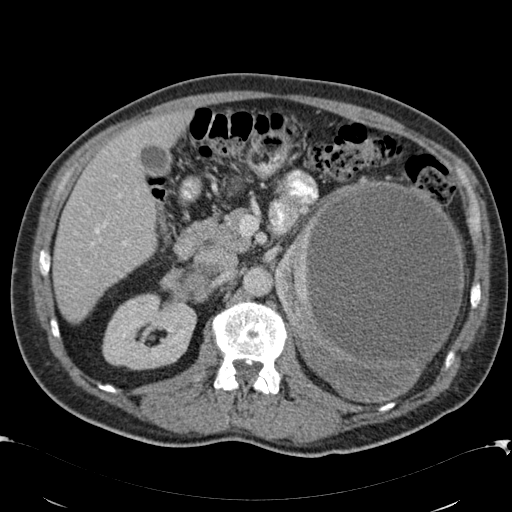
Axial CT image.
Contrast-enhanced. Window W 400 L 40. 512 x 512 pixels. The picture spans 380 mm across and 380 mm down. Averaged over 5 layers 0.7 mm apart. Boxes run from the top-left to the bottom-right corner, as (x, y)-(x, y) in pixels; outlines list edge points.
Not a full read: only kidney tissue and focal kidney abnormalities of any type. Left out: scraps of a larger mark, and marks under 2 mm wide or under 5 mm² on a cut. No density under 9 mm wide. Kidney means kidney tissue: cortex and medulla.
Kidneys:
Right kidney tissue: outline (144, 295) (156, 296) (158, 298) (158, 308) (162, 311) (168, 309) (175, 303) (185, 304) (192, 308) (197, 315) (197, 323) (195, 331) (193, 332) (191, 340) (189, 341) (187, 346) (187, 350) (186, 349) (180, 357) (166, 365) (147, 368) (146, 370) (132, 369) (126, 364) (110, 363) (104, 355) (103, 343) (112, 316) (125, 303) (139, 296). Left kidney tissue: outline (322, 203) (323, 205) (307, 238) (306, 275) (307, 292) (310, 307) (316, 322) (325, 336) (338, 349) (348, 354) (374, 360) (390, 360) (415, 357) (425, 354) (439, 347) (428, 367) (416, 380) (412, 387) (405, 394) (397, 399) (385, 401) (382, 403) (362, 403) (354, 399) (345, 397) (341, 393) (344, 393) (344, 392) (309, 371) (304, 366) (300, 358) (297, 346) (291, 334) (286, 314) (278, 298) (275, 282) (275, 270) (293, 244) (305, 219) (317, 205).
[{"finding": "lesion", "kidney": "left", "size": "138 by 125 mm", "density": "mean about 15 HU, near water density, lower than the kidney tissue beside it (about 55 HU)", "location": "outline (362, 182) (389, 182) (416, 190) (427, 198) (434, 201) (442, 209) (448, 216) (452, 225) (454, 226) (454, 230) (458, 236) (458, 240) (462, 248) (464, 266) (464, 284) (461, 305) (458, 310) (457, 317) (454, 320) (454, 323) (444, 340) (436, 349) (426, 354) (416, 357) (391, 360) (373, 360) (353, 356) (337, 349) (325, 337) (313, 317) (307, 293) (307, 237) (324, 201) (343, 187)"}]
No focal abnormality is marked in the right kidney on this image.